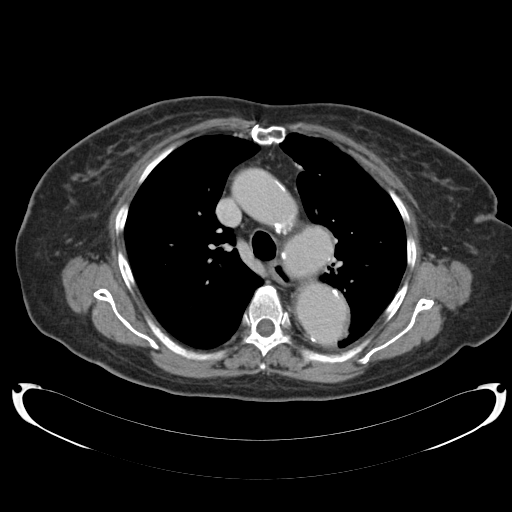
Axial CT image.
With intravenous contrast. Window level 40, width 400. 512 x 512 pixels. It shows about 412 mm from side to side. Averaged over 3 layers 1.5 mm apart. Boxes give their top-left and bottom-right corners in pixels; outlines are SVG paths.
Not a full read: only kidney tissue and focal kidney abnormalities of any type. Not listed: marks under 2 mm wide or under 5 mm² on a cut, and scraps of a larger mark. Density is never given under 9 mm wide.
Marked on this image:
The slice lies above the level of the kidneys, by roughly 18 cm; no kidney tissue is cut.